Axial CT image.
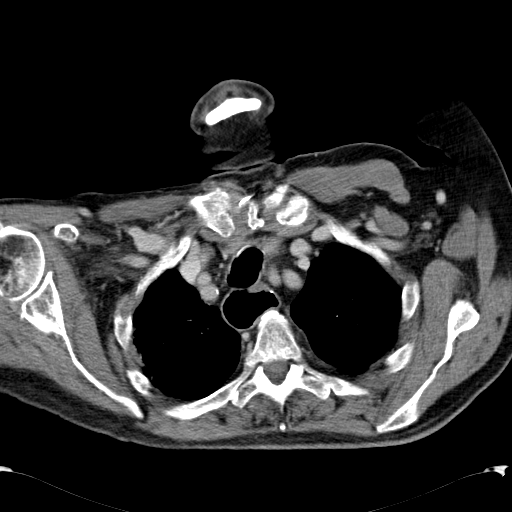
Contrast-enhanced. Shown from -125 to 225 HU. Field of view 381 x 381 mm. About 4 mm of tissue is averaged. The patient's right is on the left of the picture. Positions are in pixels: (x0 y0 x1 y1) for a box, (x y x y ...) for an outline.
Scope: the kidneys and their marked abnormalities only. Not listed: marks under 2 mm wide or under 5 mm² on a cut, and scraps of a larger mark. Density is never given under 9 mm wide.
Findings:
The slice lies above the level of the kidneys, by roughly 22 cm; no kidney tissue is cut.